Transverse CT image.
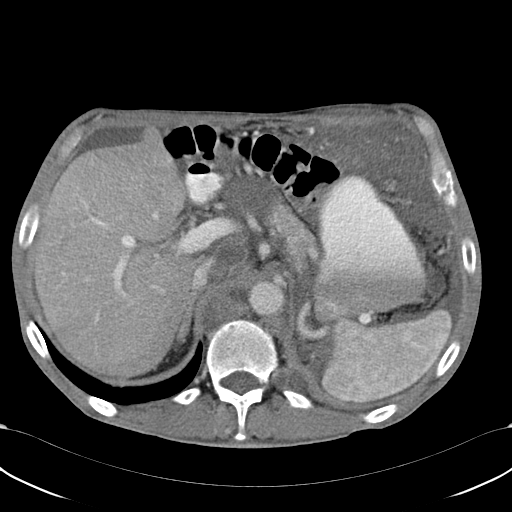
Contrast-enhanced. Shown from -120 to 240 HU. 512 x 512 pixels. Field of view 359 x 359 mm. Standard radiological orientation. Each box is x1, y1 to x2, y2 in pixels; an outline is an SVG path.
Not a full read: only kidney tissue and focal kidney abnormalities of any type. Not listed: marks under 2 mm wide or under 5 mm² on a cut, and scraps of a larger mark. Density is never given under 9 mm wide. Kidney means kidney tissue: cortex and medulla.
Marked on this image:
This slice is less than 3 cm above the level of the kidney and shows no kidney.